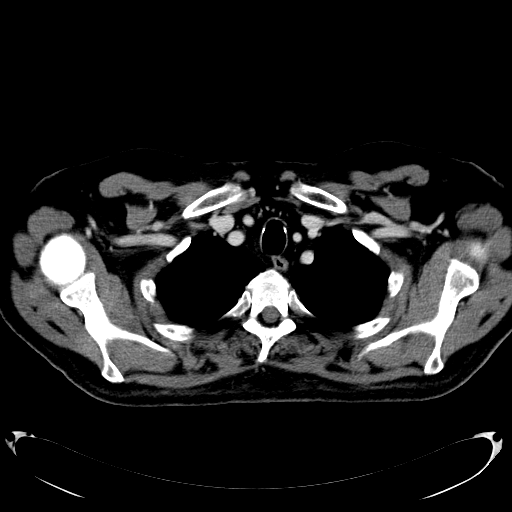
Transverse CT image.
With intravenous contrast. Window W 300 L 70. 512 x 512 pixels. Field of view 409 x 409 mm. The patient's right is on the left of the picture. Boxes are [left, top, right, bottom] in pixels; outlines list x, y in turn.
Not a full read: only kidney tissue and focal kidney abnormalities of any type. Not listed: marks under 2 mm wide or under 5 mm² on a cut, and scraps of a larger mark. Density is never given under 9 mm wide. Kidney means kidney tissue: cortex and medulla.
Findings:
No kidney is on this slice, which lies roughly 22 cm above the level of the kidneys.